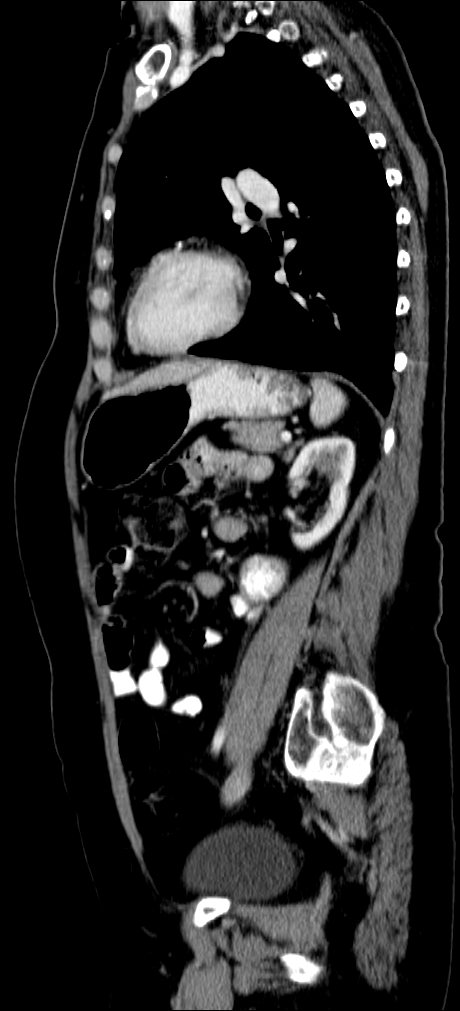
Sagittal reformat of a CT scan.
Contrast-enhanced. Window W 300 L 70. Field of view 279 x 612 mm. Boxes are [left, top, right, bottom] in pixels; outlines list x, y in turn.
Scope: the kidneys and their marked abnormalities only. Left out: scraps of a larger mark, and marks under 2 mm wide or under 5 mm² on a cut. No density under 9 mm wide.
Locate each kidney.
The left renal parenchyma is at [287, 432, 356, 551].
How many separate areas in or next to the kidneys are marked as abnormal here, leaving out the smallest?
None.
The left kidney shows no marked focal lesion here.